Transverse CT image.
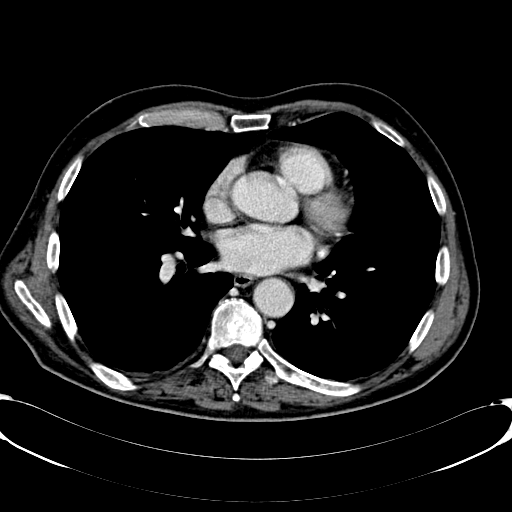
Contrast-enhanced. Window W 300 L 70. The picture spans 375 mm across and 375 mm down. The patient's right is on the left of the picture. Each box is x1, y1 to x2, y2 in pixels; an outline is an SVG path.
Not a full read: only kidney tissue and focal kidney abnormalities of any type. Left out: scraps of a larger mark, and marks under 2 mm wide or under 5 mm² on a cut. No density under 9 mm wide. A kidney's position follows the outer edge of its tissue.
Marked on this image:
The slice lies above the level of the kidneys, by about 12 cm; no kidney tissue is cut.